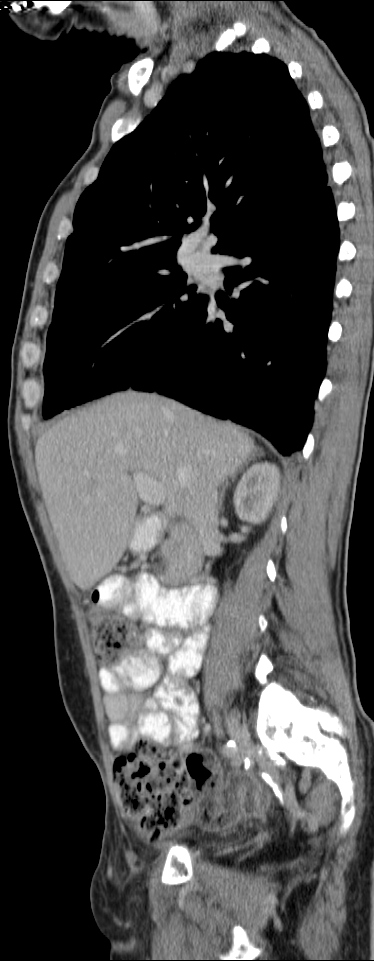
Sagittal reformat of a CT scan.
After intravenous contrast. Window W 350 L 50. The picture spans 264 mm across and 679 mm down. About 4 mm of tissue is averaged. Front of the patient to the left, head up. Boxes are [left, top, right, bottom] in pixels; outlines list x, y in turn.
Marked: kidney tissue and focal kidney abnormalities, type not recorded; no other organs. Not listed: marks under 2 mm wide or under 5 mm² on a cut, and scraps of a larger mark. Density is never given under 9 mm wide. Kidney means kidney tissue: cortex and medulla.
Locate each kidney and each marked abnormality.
Right kidney [231, 460, 284, 527].
No abnormality is recorded in the right kidney on this cut.